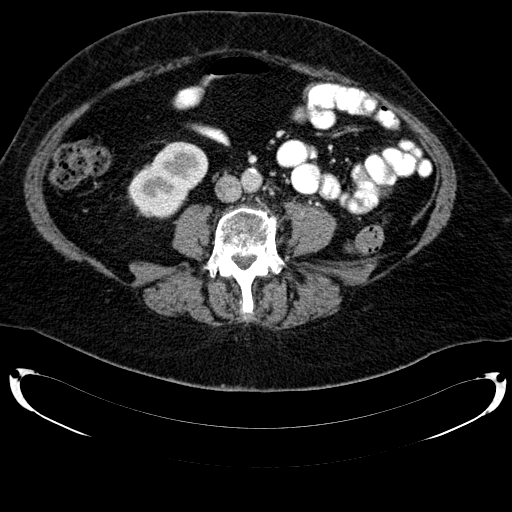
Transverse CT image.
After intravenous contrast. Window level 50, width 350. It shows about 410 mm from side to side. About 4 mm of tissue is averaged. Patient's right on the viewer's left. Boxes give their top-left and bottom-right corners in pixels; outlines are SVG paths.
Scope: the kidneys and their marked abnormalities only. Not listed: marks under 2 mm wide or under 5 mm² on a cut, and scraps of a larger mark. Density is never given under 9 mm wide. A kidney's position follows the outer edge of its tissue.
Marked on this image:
Right kidney x1=126 y1=141 x2=210 y2=216. The left kidney is not seen on this cut.
The right kidney shows no marked focal lesion here.